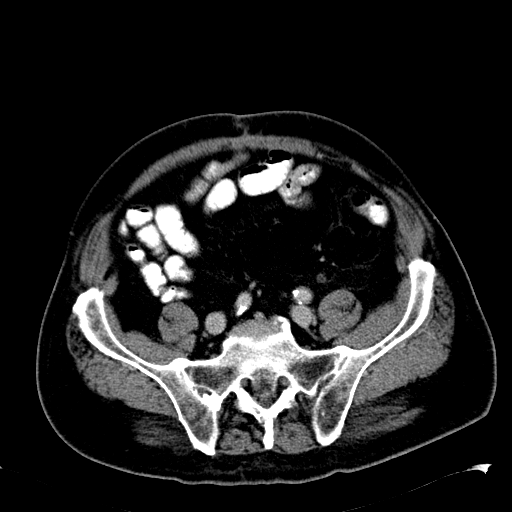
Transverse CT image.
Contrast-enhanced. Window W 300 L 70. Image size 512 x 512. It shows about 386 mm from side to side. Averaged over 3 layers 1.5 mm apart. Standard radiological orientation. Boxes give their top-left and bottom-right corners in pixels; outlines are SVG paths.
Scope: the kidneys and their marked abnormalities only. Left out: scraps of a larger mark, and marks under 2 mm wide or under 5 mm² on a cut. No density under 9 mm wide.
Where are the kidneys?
The slice lies below the level of the kidney, by about 4 cm; no kidney tissue is cut.
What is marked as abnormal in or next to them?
None.